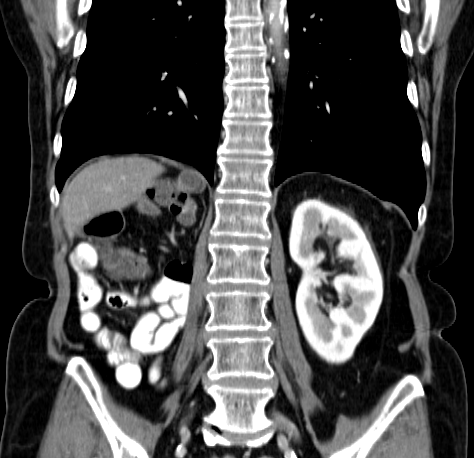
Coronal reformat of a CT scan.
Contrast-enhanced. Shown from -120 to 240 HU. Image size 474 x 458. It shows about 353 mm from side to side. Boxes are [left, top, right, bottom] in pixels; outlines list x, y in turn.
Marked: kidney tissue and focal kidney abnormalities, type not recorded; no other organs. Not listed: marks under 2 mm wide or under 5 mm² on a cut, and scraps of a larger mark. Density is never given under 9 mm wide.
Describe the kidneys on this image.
The right kidney is absent. Left kidney tissue: outline [308, 199, 321, 200, 333, 208, 337, 208, 342, 212, 345, 212, 358, 222, 371, 244, 372, 250, 375, 254, 382, 274, 383, 296, 375, 320, 368, 331, 364, 334, 358, 345, 356, 346, 352, 356, 348, 360, 340, 363, 327, 361, 312, 347, 301, 327, 296, 308, 296, 297, 298, 286, 302, 278, 302, 271, 294, 262, 290, 255, 290, 233, 293, 224, 294, 212, 298, 204].
The left kidney shows no marked lesion here.